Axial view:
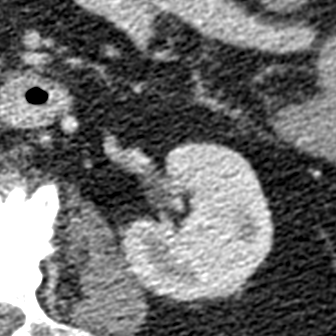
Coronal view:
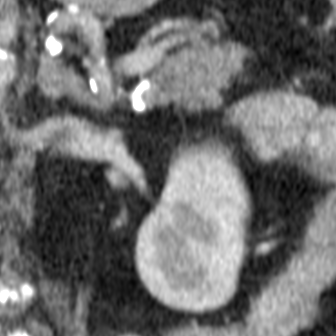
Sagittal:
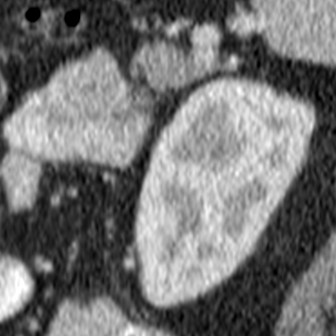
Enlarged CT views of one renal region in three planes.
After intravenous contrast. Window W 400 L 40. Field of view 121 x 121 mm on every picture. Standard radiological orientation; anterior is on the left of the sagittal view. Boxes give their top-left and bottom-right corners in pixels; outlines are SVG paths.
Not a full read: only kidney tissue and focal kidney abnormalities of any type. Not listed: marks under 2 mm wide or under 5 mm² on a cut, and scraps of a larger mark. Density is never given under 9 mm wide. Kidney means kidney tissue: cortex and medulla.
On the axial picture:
Left kidney tissue: outline M187 142H211L213 146L231 148L241 157L248 159V163L253 168L255 177L259 179V183L262 184L264 197L268 199L270 219L273 220V242L270 243V253L264 258L262 265L255 269L253 276L244 284L242 291H238L233 293L231 296H224L222 298H193L191 302H184L181 298L161 296L160 293H155L148 287L141 285L139 278L134 273V269L130 267V263L128 258L125 256V251L123 249V229L128 224H132L134 220H155L157 224L172 226V228L176 231L191 218L192 195L187 193L184 189L177 187L176 184H172L170 182V173L166 170V154L169 153L172 148L185 146Z, at the level of its middle third.
No abnormality is recorded in the left kidney on this cut.
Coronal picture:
Left kidney tissue: outline M185 147H224L237 166L247 190L250 202L247 216V237L244 243V257L238 274L237 286L228 303L209 314H180L168 306L162 305L160 301L145 287L136 266V238L140 225L146 215L152 212L159 202L165 188L170 165L178 152Z.
The left kidney shows no marked abnormality here.
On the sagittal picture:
Left kidney tissue: outline M228 78L252 80L258 83H264L280 95L295 97L303 100L309 105L313 111L315 120L312 136L309 140L307 154L301 170L297 174L296 179L282 199L281 203L276 208V211L263 231L259 242L251 254L227 280L222 282L218 287L211 289L203 296L197 297L185 305L170 307L152 305L145 295L142 284L141 258L136 247V223L142 188L152 160L154 148L162 136L163 131L172 122L189 97L209 83Z.
No abnormality is recorded in the left kidney on this cut.